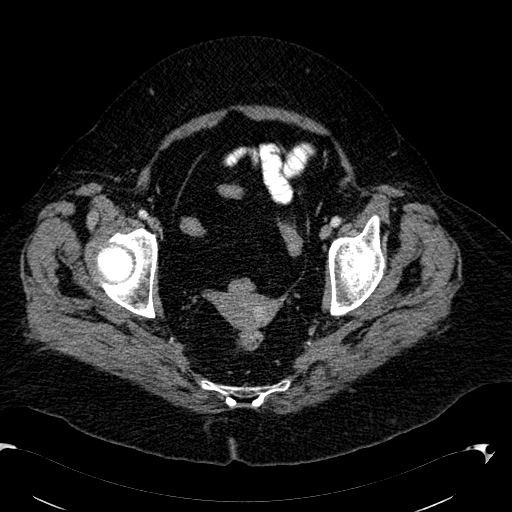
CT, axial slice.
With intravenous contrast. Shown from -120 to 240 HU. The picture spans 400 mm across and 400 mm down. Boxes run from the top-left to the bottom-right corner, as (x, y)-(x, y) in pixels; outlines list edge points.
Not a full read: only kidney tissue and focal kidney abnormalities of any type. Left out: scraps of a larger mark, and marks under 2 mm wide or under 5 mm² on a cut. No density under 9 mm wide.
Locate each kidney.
This slice is roughly 15 cm below the level of the kidneys and shows no kidney.
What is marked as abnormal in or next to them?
None.